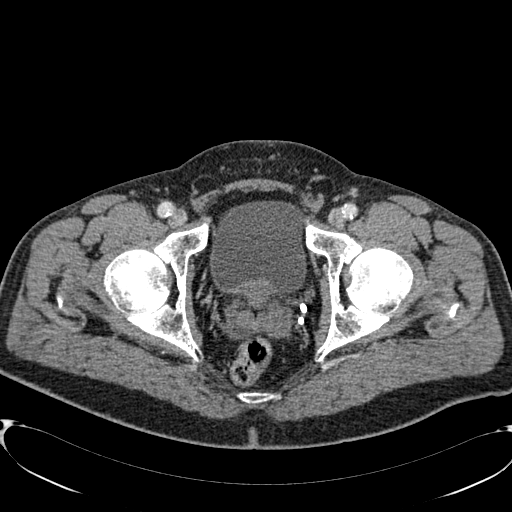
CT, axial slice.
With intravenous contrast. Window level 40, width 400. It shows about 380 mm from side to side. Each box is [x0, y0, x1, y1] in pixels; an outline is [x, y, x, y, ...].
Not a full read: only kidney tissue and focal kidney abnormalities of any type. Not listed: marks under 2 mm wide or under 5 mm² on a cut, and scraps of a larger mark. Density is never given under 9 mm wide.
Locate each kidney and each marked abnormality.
This slice is roughly 18 cm below the level of the kidney and shows no kidney.